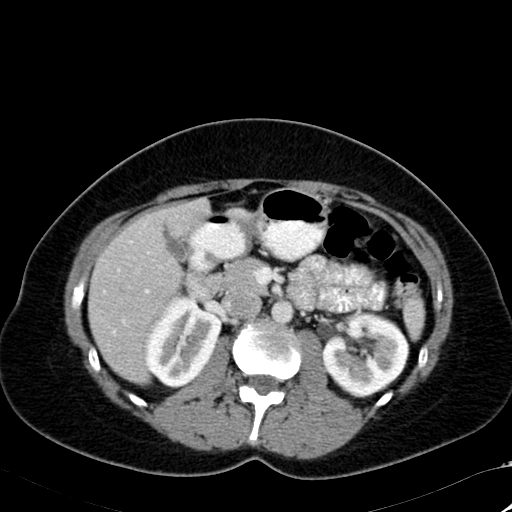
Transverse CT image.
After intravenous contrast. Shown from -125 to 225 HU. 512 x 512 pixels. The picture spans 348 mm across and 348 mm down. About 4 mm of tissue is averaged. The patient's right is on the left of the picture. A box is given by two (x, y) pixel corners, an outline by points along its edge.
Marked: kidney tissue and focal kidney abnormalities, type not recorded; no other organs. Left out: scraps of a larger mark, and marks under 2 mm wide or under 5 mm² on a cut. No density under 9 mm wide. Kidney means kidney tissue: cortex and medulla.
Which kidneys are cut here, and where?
Right kidney tissue: (144, 296)-(223, 389); the slice crosses its upper pole. Left kidney (322, 314)-(411, 399); the slice crosses its mid portion.
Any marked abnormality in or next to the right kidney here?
No. No lesion is recorded in the right kidney on this cut.
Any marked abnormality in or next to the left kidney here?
No. No lesion is recorded in the left kidney on this cut.